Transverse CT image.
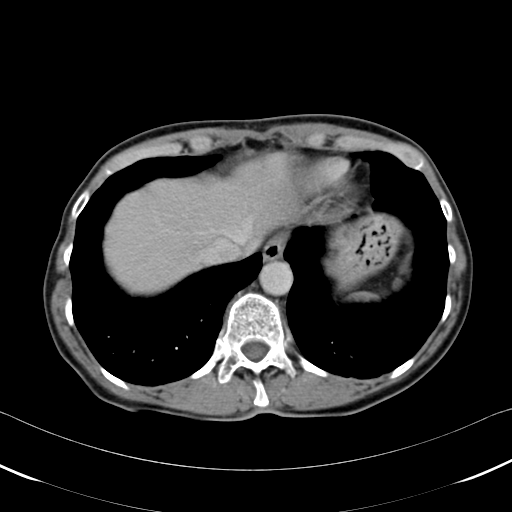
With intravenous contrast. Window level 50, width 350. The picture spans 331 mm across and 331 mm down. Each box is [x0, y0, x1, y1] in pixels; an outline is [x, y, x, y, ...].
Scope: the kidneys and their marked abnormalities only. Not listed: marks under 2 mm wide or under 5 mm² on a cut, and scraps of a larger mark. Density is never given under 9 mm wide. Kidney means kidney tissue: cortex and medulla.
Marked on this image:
No kidney is on this slice, which lies about 4 cm above the level of the kidneys.